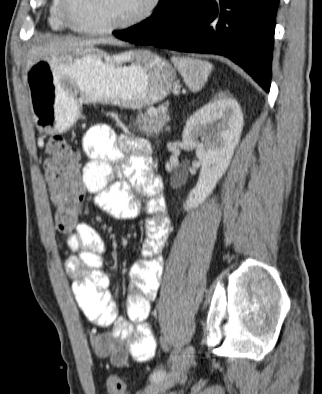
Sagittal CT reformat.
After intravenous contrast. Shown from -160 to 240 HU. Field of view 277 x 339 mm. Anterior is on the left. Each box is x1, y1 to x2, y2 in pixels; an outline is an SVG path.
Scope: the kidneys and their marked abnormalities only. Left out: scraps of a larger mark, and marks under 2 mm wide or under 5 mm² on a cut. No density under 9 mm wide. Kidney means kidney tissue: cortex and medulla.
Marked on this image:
The left renal parenchyma is at x1=180 y1=89 x2=245 y2=207.
Focal lesion of the left kidney, at x1=213 y1=95 x2=222 y2=98; seen only at its margin on this cut.